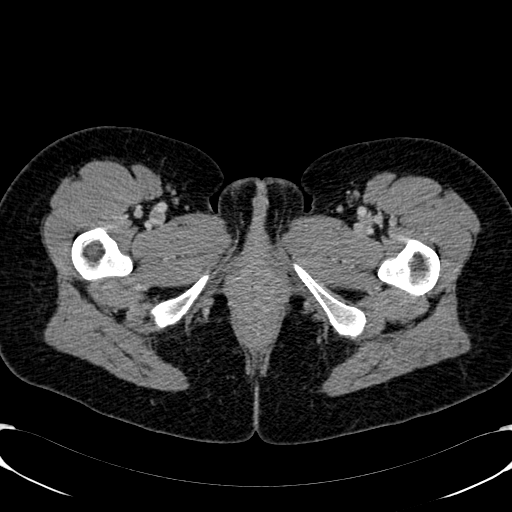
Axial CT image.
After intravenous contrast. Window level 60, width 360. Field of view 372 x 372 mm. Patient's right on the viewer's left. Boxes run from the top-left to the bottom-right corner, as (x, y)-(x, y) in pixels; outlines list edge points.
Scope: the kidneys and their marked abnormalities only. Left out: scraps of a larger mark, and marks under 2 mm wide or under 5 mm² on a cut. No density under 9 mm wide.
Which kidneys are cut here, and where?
No kidney is on this slice, which lies roughly 21 cm below the level of the kidneys.
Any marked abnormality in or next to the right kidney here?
No.
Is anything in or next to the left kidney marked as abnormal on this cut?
No.